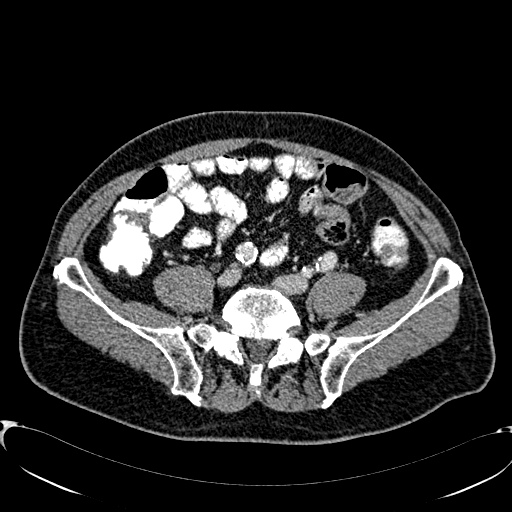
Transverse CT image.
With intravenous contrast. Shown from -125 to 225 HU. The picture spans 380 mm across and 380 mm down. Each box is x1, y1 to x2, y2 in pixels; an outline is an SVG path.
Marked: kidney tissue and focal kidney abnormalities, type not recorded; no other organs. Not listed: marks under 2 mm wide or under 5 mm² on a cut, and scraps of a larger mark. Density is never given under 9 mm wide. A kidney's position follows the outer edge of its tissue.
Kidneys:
No kidney is on this slice, which lies roughly 6 cm below the level of the kidney.